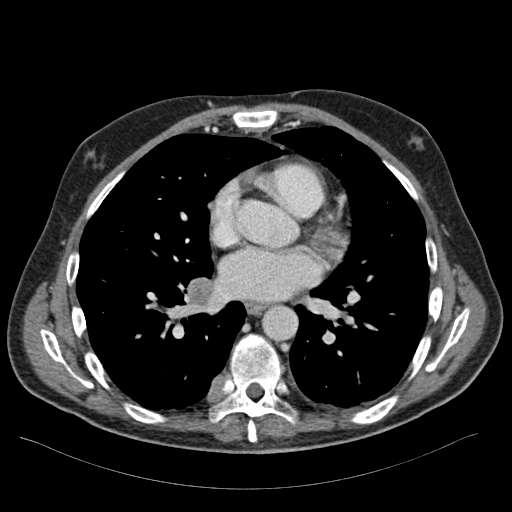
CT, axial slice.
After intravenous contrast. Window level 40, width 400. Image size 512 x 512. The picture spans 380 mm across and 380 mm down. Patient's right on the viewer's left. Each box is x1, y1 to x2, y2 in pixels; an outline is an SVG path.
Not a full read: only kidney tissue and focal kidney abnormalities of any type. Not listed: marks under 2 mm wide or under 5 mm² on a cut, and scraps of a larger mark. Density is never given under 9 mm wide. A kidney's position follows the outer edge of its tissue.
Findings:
This slice is roughly 12 cm above the level of the kidneys and shows no kidney.